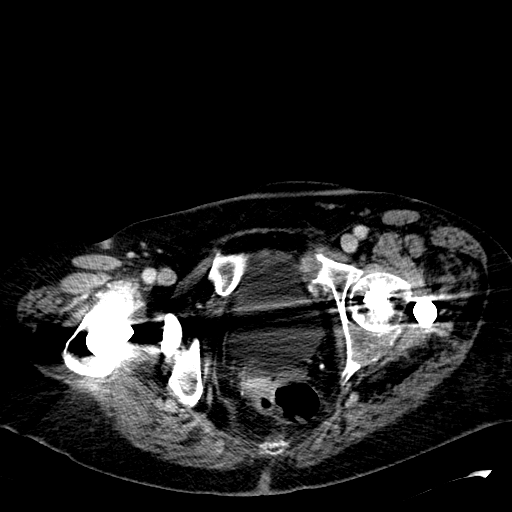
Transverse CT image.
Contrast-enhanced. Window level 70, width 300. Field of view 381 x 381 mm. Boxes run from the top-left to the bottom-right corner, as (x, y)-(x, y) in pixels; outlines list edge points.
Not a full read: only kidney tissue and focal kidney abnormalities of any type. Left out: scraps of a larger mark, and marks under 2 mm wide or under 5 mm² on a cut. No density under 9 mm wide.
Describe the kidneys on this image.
No kidney is on this slice, which lies roughly 15 cm below the level of the kidneys.